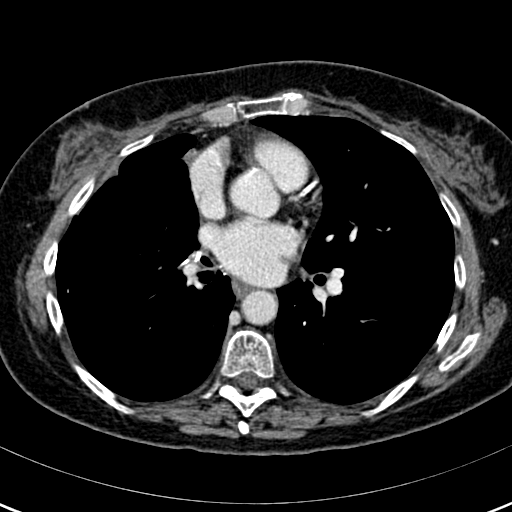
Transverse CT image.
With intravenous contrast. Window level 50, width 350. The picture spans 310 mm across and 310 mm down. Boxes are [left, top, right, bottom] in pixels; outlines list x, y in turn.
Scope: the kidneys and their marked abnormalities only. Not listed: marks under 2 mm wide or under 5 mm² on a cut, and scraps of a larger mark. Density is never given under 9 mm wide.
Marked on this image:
No kidney is on this slice, which lies about 11 cm above the level of the kidneys.